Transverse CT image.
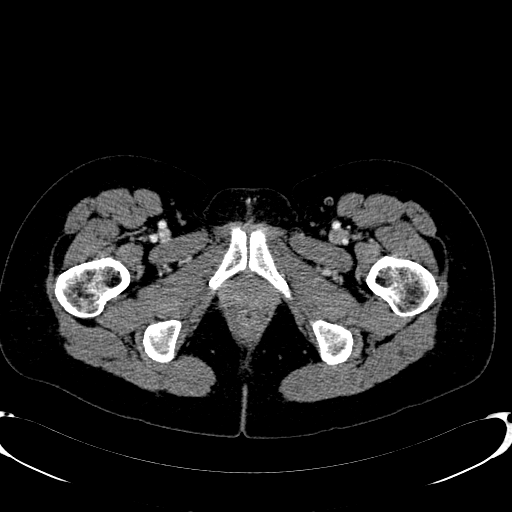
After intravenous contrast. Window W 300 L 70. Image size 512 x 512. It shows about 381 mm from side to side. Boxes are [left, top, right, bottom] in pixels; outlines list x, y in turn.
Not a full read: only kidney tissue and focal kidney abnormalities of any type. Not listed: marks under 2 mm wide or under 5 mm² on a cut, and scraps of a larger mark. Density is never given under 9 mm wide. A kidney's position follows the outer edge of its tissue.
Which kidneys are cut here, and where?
The slice lies below the level of the kidneys, by roughly 22 cm; no kidney tissue is cut.
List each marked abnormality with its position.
None.